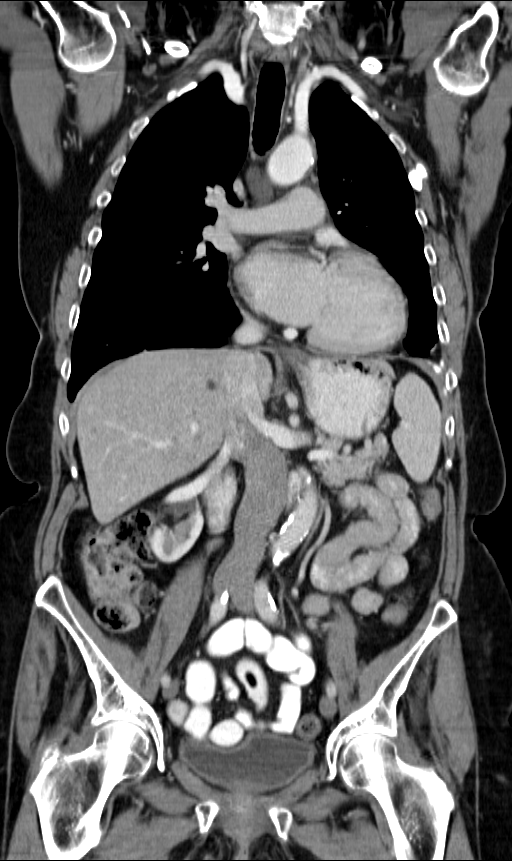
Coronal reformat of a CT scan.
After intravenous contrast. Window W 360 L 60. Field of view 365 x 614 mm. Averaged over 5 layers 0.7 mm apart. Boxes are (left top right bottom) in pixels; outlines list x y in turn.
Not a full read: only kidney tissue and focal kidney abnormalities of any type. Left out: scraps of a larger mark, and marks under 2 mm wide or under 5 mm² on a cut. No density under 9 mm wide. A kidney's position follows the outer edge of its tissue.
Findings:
Right kidney tissue: (148 506 205 566). The left kidney is not seen on this cut.
| Finding | Site and notes | Size | Density | Location |
|---|---|---|---|---|
| abnormality, right kidney | under 5 mm on this cut | - | - | (184 532 191 540) |